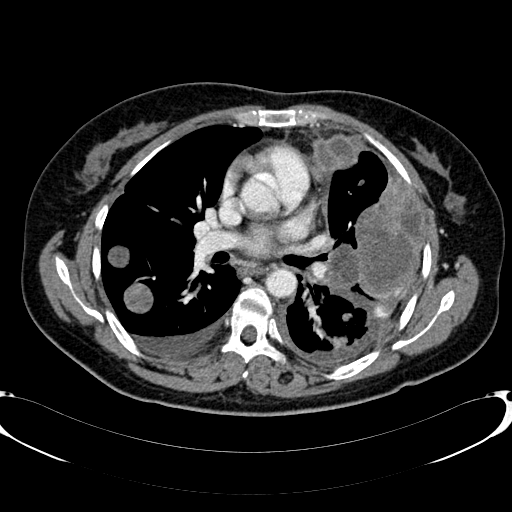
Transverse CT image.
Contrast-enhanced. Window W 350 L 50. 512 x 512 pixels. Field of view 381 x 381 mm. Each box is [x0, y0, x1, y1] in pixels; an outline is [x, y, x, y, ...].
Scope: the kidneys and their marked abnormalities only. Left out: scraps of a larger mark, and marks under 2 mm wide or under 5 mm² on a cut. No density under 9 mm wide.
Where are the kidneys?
The slice lies above the level of the kidneys, by about 11 cm; no kidney tissue is cut.
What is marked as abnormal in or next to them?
None.